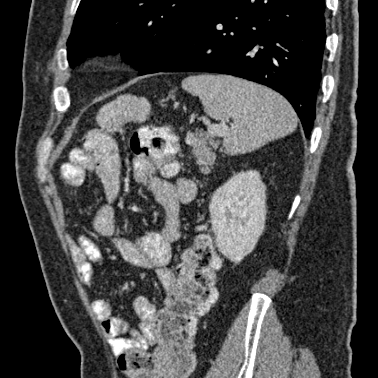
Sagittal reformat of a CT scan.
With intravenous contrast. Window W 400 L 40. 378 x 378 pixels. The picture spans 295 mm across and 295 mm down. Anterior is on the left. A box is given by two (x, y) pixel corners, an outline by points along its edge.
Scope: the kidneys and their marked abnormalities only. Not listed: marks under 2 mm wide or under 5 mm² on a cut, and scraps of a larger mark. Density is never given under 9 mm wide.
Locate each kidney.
Left kidney tissue: (208, 170)-(269, 265).
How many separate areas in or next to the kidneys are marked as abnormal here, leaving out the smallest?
None.
No focal abnormality is marked in the left kidney on this image.